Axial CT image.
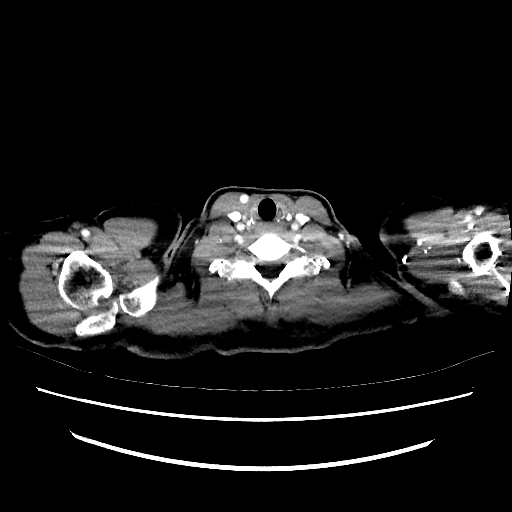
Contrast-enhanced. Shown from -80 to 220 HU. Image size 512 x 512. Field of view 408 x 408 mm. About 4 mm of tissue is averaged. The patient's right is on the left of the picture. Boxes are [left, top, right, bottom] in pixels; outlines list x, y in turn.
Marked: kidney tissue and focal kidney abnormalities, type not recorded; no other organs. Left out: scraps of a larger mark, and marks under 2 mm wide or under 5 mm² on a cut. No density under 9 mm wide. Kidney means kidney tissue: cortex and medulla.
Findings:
This slice is about 28 cm above the level of the kidneys and shows no kidney.